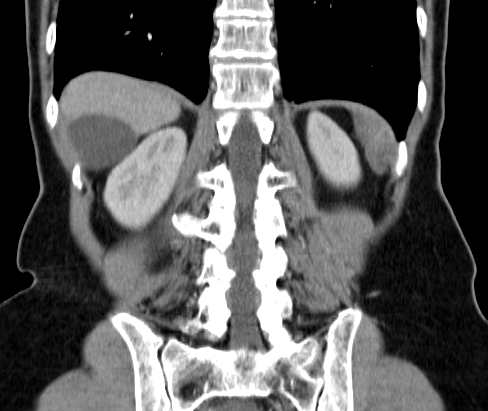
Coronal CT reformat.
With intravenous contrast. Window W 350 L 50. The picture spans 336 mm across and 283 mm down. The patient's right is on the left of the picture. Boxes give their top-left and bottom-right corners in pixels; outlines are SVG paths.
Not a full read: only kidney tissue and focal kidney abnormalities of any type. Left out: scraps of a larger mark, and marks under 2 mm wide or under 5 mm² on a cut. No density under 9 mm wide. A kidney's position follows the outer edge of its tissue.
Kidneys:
Right kidney x1=103 y1=126 x2=189 y2=228. Left kidney x1=305 y1=109 x2=362 y2=186.
No focal abnormality is recorded in the right kidney on this cut.